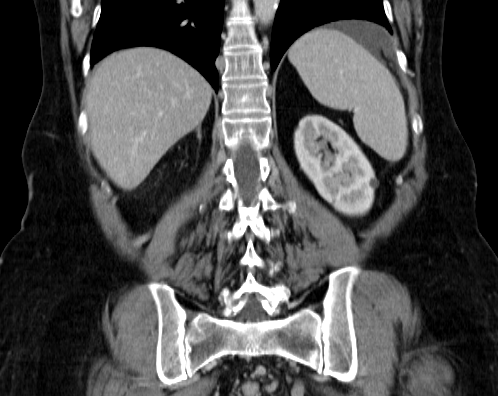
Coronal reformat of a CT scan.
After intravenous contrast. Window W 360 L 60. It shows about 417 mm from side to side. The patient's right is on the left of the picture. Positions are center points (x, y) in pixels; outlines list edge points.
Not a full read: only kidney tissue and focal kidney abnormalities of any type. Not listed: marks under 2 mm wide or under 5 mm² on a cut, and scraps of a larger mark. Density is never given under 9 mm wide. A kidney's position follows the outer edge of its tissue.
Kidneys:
No right kidney on this image. Left kidney tissue: outline (306, 115) (323, 115) (326, 118) (329, 118) (340, 126) (354, 140) (366, 156) (375, 176) (370, 181) (370, 185) (375, 189) (374, 200) (367, 213) (363, 215) (346, 215) (339, 212) (320, 195) (313, 183) (302, 170) (299, 161) (296, 157) (294, 134) (300, 120).
[{"finding": "focal lesion", "kidney": "left", "notes": "smaller than 5 mm in this plane", "location": "center (334, 201)"},
{"finding": "focal lesion", "kidney": "left", "site": "lateral part", "size": "9 mm", "location": "center (374, 182)"}]